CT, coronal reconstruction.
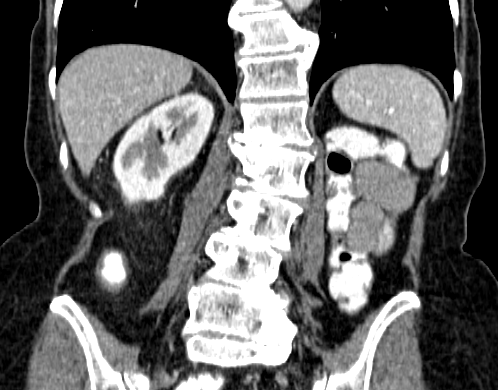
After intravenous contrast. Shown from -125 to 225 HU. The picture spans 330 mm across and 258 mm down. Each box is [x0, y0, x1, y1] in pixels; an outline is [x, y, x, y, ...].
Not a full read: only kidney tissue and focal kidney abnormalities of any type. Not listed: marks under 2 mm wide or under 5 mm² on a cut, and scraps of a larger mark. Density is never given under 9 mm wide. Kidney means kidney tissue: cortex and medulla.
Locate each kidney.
Right kidney tissue: [112, 91, 215, 206]. The left kidney is not seen on this cut.
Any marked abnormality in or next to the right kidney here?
Yes. Right renal focal abnormality, at [143, 110, 152, 116]; under 5 mm on this cut.
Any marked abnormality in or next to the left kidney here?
No.